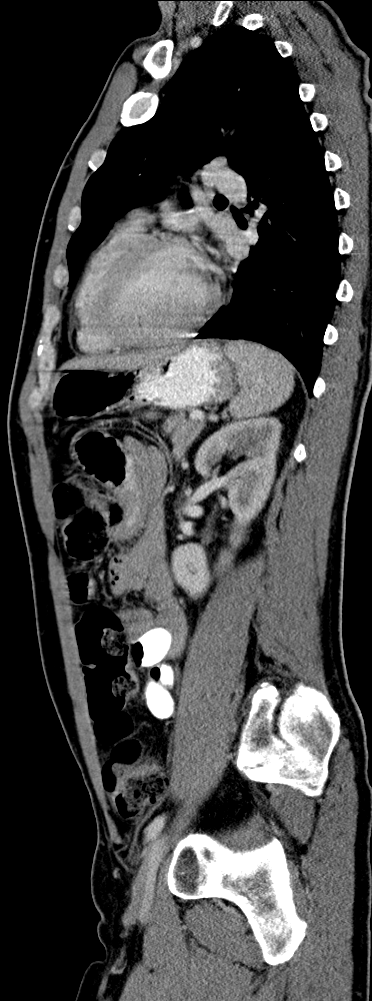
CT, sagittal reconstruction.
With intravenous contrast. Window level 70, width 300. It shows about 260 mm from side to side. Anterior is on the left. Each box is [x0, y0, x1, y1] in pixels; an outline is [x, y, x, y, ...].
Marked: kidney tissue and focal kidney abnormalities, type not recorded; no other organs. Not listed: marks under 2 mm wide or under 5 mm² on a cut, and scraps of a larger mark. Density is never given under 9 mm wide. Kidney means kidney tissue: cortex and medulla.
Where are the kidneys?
Left kidney tissue: [170, 415, 283, 601].
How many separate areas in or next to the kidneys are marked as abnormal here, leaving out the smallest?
None.
No focal lesion is recorded in the left kidney on this cut.